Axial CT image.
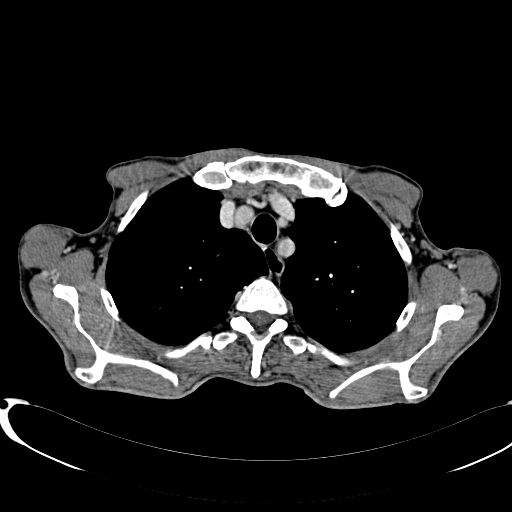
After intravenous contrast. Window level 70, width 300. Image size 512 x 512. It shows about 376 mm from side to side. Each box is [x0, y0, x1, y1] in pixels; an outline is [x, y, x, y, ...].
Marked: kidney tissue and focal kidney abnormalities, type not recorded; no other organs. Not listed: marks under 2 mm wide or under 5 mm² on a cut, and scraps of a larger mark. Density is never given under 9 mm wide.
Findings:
The slice lies above the level of the kidneys, by about 21 cm; no kidney tissue is cut.